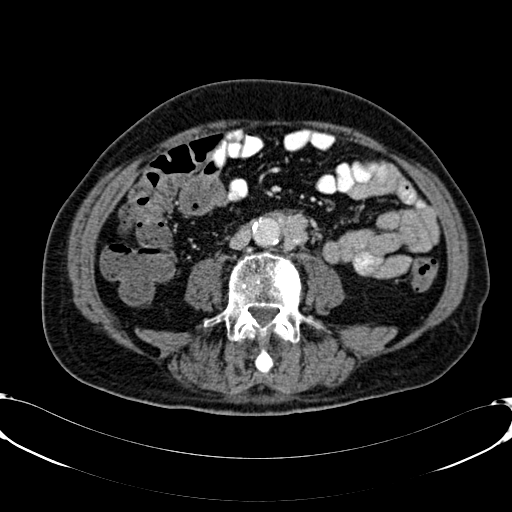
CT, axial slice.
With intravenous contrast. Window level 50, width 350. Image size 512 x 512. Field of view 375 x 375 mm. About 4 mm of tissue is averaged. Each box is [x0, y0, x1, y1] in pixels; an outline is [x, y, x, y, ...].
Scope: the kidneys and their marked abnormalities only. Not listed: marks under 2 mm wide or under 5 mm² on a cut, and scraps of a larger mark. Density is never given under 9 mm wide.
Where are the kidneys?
No kidney is on this slice, which lies less than 3 cm below the level of the kidneys.
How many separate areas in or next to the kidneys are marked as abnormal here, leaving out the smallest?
None.